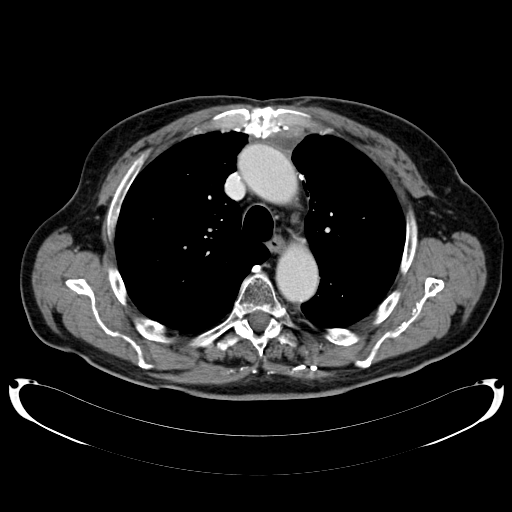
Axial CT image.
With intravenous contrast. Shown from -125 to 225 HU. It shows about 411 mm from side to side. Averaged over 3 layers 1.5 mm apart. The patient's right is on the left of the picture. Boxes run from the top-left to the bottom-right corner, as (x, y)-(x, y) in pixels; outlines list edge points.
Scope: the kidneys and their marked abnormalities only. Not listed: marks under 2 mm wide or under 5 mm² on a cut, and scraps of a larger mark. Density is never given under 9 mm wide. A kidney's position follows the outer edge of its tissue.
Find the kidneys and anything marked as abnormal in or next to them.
The slice lies above the level of the kidneys, by about 19 cm; no kidney tissue is cut.